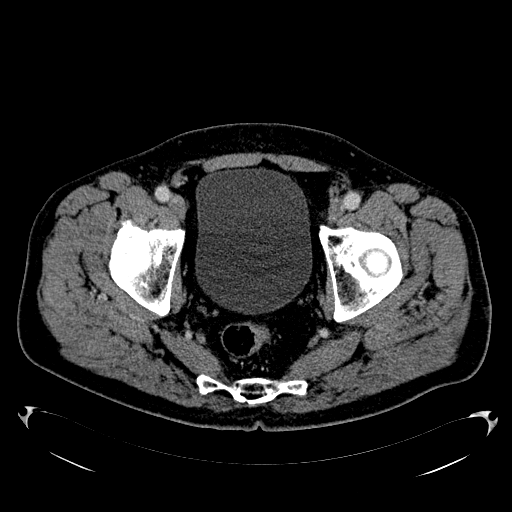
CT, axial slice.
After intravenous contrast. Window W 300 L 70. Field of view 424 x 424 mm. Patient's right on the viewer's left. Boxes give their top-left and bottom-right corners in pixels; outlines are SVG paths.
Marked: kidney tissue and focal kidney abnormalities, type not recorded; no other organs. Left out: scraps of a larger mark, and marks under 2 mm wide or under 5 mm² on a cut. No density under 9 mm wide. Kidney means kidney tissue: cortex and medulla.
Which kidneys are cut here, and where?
This slice is roughly 15 cm below the level of the kidney and shows no kidney.
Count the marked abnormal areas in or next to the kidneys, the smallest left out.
None.